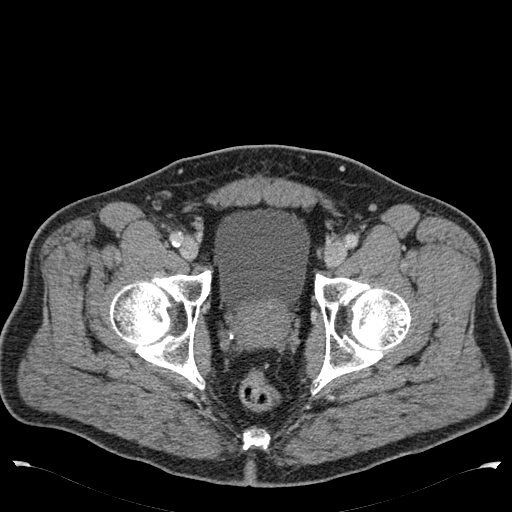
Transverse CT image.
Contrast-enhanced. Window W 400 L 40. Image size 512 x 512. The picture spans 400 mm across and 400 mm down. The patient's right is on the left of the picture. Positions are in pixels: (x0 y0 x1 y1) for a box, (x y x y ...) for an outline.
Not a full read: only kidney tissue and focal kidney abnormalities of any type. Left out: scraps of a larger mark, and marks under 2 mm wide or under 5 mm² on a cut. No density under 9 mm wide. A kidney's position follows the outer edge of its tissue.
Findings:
No kidney is on this slice, which lies roughly 17 cm below the level of the kidneys.